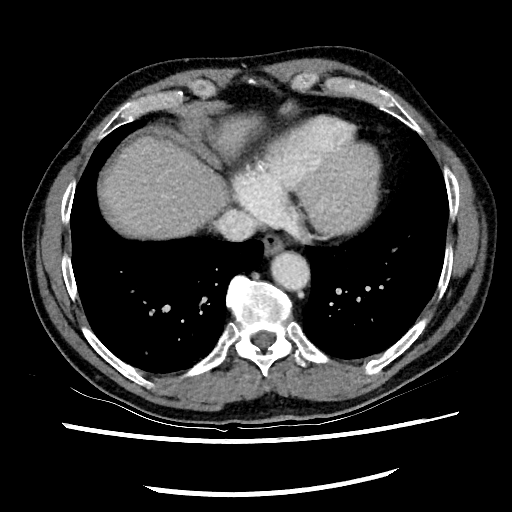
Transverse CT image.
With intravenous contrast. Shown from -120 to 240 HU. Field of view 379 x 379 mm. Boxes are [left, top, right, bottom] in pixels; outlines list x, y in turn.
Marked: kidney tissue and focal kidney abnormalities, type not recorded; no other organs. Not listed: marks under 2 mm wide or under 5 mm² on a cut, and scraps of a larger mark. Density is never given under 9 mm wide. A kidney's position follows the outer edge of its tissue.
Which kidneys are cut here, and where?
This slice is about 8 cm above the level of the kidneys and shows no kidney.
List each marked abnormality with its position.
None.